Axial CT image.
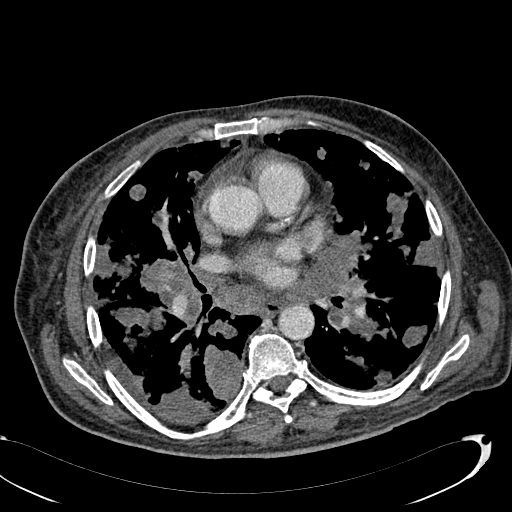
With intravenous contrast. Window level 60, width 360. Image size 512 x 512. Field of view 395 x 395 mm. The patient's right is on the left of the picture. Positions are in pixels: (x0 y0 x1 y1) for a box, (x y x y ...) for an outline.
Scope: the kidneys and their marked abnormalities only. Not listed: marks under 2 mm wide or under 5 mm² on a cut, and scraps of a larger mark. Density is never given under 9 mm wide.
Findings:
No kidney is on this slice, which lies roughly 12 cm above the level of the kidneys.